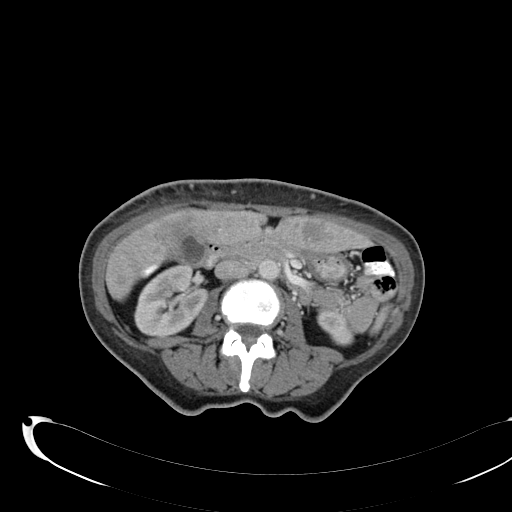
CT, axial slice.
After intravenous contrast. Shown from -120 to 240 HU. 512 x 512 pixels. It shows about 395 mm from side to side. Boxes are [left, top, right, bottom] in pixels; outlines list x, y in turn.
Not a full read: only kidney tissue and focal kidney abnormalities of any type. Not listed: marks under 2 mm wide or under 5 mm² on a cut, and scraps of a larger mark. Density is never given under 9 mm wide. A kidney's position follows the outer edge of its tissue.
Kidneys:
Right kidney tissue: [133, 264, 211, 338]; the slice crosses its interpolar region. Left kidney tissue: [317, 310, 354, 346], at the level of its lower pole.
No lesion is recorded in either kidney on this cut.